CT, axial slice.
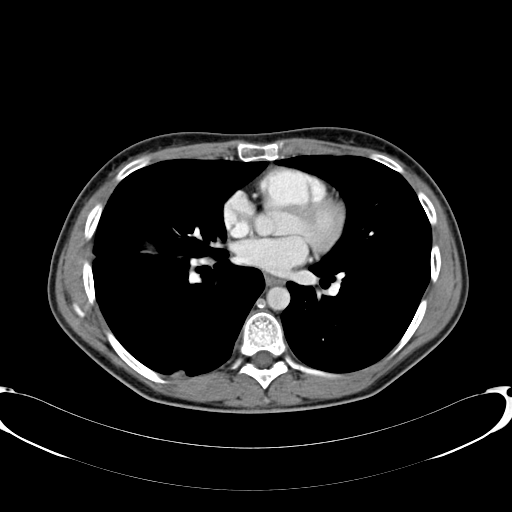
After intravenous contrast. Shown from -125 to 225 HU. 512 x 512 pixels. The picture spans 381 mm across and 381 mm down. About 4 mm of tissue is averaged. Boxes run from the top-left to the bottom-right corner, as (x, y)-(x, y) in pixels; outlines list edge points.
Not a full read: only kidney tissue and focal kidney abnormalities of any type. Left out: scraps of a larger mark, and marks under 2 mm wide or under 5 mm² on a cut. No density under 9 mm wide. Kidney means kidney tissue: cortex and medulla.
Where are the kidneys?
This slice is about 10 cm above the level of the kidneys and shows no kidney.
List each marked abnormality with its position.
None.